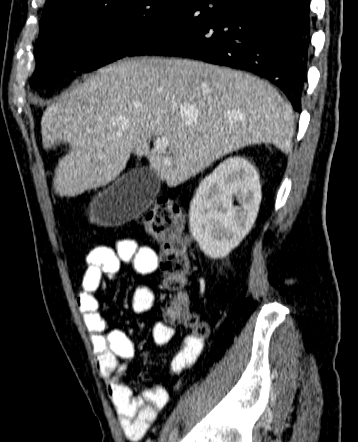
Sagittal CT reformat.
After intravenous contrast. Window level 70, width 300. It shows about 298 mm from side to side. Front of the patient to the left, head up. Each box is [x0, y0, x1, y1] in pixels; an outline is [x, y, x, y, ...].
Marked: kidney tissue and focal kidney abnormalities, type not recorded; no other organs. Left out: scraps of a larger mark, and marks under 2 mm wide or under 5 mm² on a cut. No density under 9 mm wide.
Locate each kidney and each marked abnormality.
The right renal parenchyma is at [187, 155, 264, 260].
The right kidney shows no marked abnormality here.